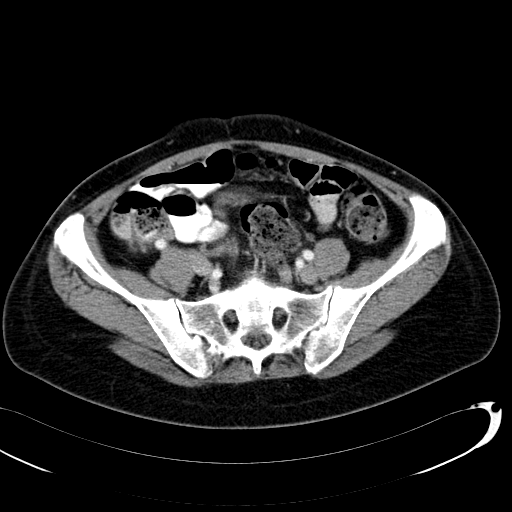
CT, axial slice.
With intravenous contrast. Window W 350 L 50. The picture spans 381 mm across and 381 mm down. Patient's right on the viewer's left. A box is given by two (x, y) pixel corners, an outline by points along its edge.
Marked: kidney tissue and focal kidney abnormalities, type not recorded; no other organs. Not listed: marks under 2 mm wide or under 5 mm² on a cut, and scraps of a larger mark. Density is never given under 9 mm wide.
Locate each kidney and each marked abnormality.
The slice lies below the level of the kidneys, by about 7 cm; no kidney tissue is cut.